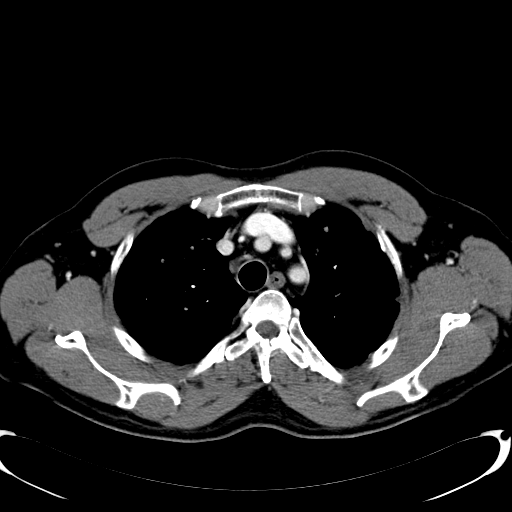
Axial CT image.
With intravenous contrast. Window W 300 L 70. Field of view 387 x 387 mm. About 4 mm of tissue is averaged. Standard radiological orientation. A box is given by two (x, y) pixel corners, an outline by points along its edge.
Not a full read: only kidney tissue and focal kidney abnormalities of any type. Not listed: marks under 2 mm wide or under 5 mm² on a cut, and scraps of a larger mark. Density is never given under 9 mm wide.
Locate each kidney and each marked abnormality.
No kidney is on this slice, which lies about 20 cm above the level of the kidney.